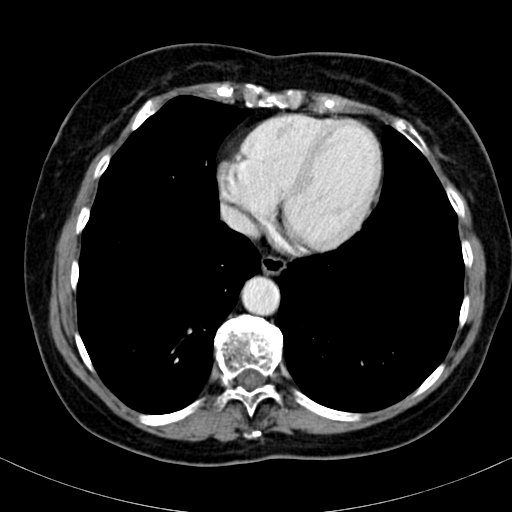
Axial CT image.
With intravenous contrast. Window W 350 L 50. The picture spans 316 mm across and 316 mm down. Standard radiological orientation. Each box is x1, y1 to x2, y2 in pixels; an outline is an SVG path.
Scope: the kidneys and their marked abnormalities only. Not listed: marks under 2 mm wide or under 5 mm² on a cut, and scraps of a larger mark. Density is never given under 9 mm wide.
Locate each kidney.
This slice is less than 3 cm above the level of the kidneys and shows no kidney.
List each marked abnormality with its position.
None.